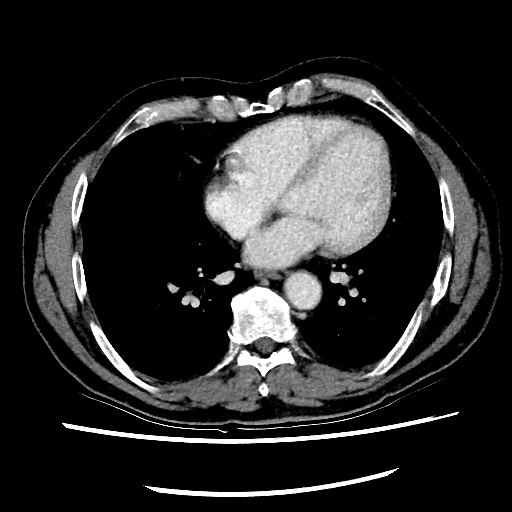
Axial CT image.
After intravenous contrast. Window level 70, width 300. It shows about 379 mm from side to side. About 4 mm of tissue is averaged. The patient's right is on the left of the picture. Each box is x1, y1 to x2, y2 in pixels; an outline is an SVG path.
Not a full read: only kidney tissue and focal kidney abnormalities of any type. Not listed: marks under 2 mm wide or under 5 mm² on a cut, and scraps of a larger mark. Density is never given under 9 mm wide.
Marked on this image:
No kidney is on this slice, which lies about 11 cm above the level of the kidneys.